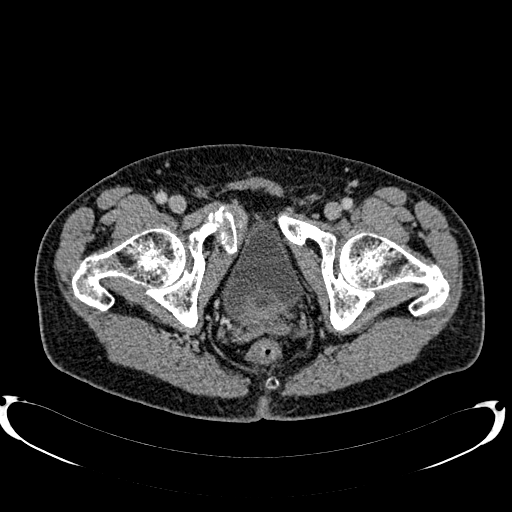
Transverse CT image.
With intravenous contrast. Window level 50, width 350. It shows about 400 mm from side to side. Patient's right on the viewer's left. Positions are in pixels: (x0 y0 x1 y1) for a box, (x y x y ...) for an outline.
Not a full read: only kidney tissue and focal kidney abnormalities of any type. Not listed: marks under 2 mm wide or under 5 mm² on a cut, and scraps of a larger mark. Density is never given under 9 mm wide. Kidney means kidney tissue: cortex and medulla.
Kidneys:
The slice lies below the level of the kidneys, by roughly 18 cm; no kidney tissue is cut.